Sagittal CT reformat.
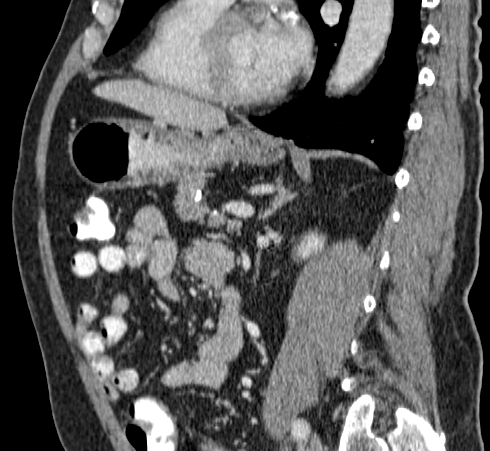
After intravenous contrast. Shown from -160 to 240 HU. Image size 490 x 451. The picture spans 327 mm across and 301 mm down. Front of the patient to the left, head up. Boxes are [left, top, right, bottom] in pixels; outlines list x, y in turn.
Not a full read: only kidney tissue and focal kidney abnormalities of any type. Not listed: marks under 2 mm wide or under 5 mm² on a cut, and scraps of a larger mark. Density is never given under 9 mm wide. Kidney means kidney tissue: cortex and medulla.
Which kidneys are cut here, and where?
Left kidney tissue: [292, 232, 328, 260].
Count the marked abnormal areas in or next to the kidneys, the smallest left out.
None.
The left kidney shows no marked focal lesion here.